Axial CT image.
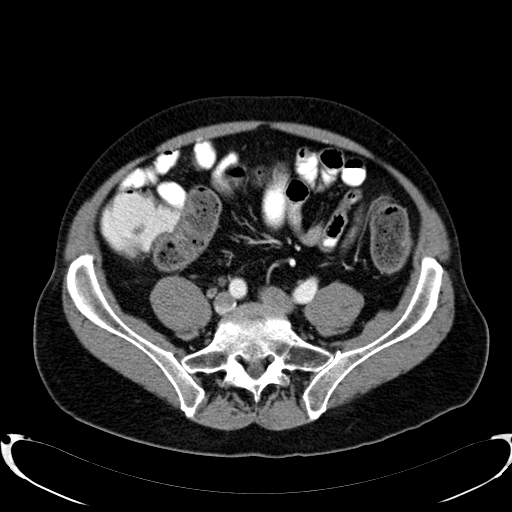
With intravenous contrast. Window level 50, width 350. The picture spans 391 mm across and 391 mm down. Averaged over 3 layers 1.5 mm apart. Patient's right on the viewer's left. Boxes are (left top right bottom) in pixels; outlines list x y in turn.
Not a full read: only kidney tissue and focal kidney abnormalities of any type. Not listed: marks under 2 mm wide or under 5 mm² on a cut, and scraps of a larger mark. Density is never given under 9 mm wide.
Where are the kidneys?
This slice is about 5 cm below the level of the kidney and shows no kidney.
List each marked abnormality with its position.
None.